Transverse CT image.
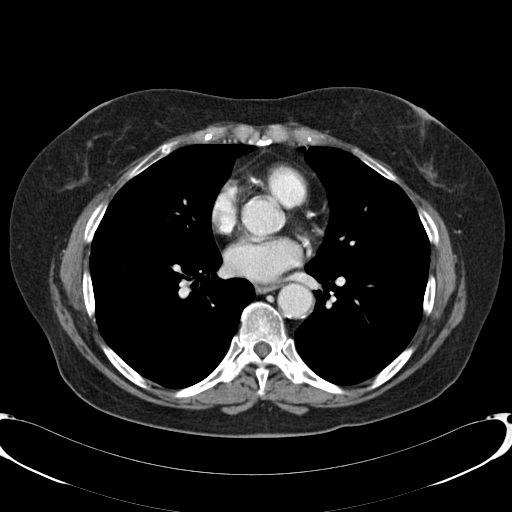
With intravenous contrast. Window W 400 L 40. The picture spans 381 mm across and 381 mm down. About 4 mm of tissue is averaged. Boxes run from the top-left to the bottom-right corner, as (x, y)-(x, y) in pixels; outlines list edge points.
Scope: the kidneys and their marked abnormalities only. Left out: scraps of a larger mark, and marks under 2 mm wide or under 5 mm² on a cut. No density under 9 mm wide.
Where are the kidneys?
This slice is roughly 10 cm above the level of the kidney and shows no kidney.
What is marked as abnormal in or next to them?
None.